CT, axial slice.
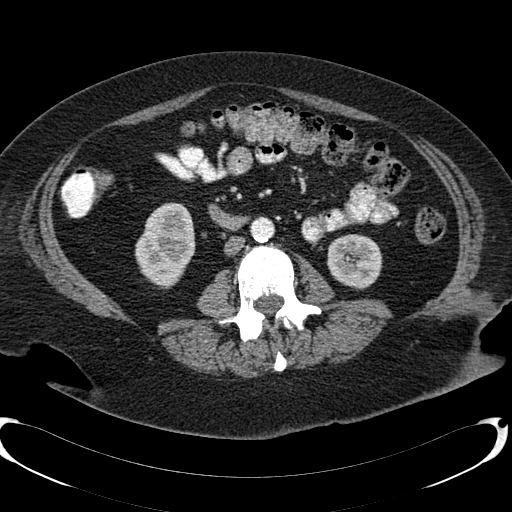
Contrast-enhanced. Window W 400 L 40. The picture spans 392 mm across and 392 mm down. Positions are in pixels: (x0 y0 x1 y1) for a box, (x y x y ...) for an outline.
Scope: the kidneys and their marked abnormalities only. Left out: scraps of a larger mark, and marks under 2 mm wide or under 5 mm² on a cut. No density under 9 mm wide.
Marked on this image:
The right renal parenchyma is at (134 201 197 290). Left kidney tissue: (326 233 384 290), cut through its lower third.
No focal lesion is recorded in either kidney on this cut.